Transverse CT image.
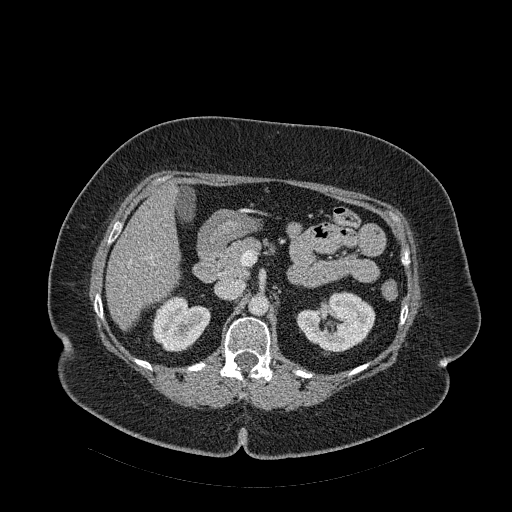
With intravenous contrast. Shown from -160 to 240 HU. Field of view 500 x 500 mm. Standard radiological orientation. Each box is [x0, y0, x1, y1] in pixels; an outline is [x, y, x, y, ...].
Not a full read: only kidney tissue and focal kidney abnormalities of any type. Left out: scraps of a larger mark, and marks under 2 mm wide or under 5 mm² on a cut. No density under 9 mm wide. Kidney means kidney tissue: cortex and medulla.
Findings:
Right kidney [152, 296, 212, 353], at the level of its upper pole. The left renal parenchyma is at [296, 291, 377, 353].
No abnormality is recorded in either kidney on this cut.